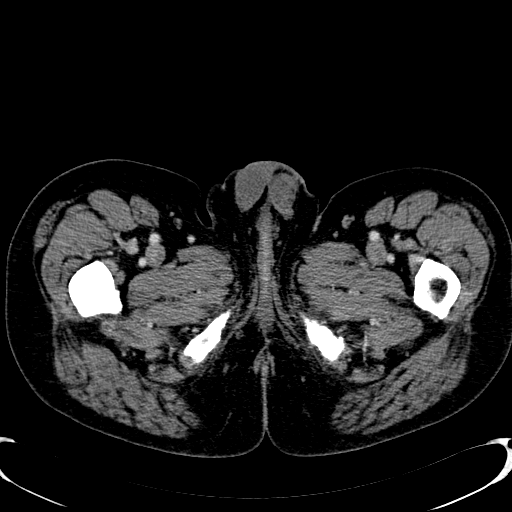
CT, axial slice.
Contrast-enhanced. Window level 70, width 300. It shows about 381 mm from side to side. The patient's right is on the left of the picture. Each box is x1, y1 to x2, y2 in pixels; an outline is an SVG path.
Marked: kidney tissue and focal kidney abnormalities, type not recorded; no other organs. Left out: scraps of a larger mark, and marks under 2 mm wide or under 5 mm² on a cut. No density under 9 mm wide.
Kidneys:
This slice is roughly 24 cm below the level of the kidneys and shows no kidney.